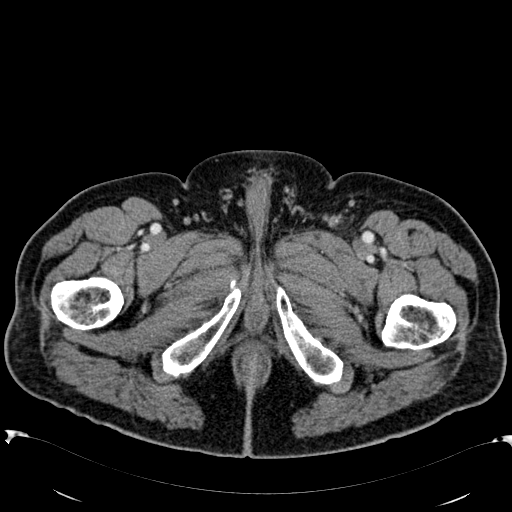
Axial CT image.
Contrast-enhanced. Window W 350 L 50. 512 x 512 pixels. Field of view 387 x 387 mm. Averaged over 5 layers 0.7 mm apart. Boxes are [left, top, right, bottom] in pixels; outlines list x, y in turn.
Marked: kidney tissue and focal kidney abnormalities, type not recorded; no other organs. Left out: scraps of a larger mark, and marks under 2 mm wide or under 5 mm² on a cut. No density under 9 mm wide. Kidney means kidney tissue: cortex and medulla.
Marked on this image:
No kidney is on this slice, which lies about 24 cm below the level of the kidneys.